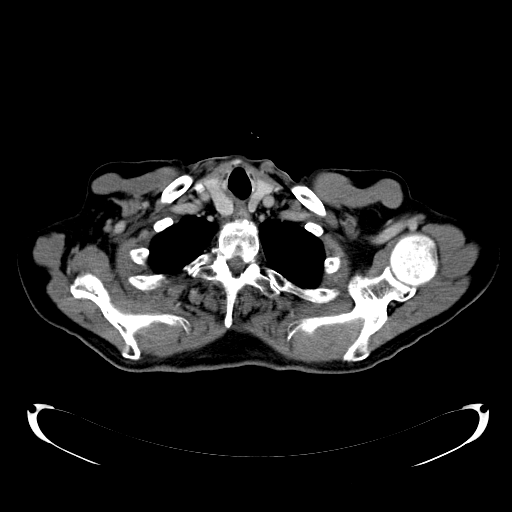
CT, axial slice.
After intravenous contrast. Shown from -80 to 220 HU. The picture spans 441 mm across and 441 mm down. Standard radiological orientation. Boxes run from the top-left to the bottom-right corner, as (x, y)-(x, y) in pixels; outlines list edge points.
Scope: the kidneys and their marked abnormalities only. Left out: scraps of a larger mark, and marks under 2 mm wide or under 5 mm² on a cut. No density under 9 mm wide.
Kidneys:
This slice is about 25 cm above the level of the kidneys and shows no kidney.